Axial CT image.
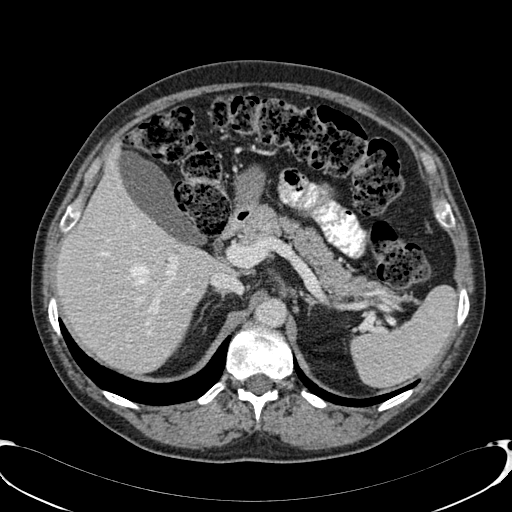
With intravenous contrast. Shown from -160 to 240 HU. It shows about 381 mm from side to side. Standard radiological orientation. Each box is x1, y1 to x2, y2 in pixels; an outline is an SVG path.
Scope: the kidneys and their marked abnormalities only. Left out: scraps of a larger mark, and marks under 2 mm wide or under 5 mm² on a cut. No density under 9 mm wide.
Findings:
This slice is less than 3 cm above the level of the kidneys and shows no kidney.